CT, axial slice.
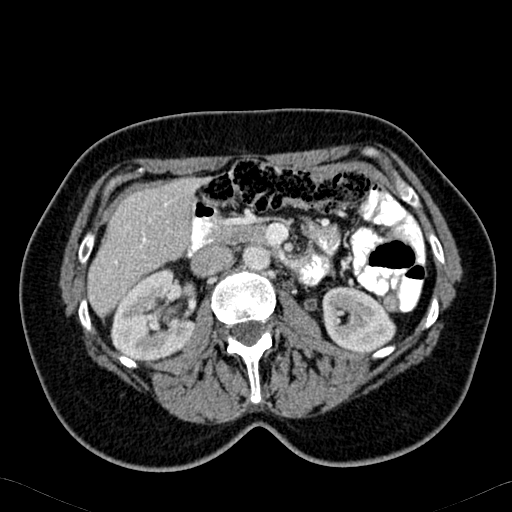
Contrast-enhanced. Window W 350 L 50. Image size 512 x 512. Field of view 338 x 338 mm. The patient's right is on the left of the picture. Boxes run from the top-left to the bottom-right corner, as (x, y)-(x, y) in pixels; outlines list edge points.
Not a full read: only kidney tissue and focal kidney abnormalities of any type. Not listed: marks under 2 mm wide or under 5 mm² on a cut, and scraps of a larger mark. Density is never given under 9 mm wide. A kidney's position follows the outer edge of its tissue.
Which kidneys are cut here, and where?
Right kidney tissue: outline (163, 269) (169, 269) (173, 272) (173, 282) (170, 287) (168, 296) (166, 295) (157, 299) (155, 306) (151, 310) (148, 310) (144, 313) (144, 317) (148, 323) (150, 332) (152, 334) (155, 334) (161, 331) (166, 332) (168, 330) (169, 332) (172, 328) (172, 324) (178, 322) (194, 322) (196, 329) (190, 337) (189, 341) (183, 347) (166, 358) (152, 361) (138, 361) (131, 359) (119, 352) (112, 343) (111, 336) (112, 322) (114, 316) (122, 300) (131, 290) (147, 277), at the level of its interpolar region. Left kidney tissue: outline (342, 287) (353, 288) (365, 293) (375, 299) (382, 306) (392, 320) (395, 327) (395, 333) (393, 337) (387, 343) (369, 352) (349, 351) (337, 344) (328, 335) (325, 329) (324, 322) (323, 298) (325, 294) (332, 289).
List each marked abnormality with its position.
No focal abnormality is marked in either kidney on this image.